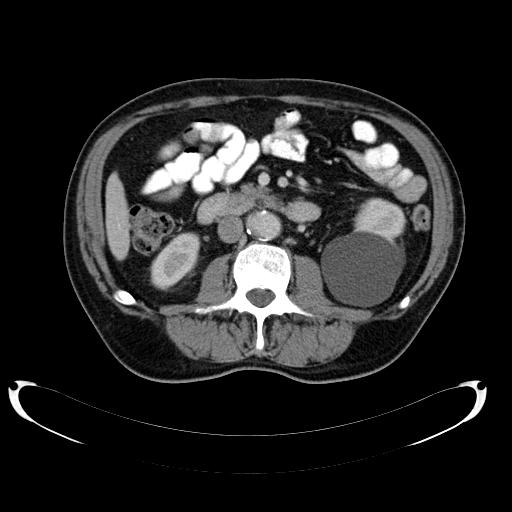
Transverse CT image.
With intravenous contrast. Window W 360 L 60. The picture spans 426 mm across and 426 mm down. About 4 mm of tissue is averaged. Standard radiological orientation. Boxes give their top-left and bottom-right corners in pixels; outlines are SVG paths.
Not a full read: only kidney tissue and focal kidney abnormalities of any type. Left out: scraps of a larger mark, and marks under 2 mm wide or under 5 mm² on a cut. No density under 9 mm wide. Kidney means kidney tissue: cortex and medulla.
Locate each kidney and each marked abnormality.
Right kidney tissue: outline M191 233L196 234L199 239V250L196 262L186 276L169 288L162 289L156 286L152 278V267L162 250L175 237L181 234Z, at the level of its lower pole. Left kidney tissue: outline M371 200H381L388 202L396 206L403 213L405 218L404 228L403 231L394 239V242L379 234L372 232L363 230L352 232L356 225L358 216L362 208L368 201Z.
72 x 67 mm focal lesion of the left kidney, outline M359 230L380 234L394 242L395 244L402 243L405 248L407 258L402 274L397 280L392 294L384 302L372 307H353L347 304H343L336 300L327 288L321 270V255L328 243L337 236L343 237Z; average density 5 HU, near water density, hypodense to the adjacent parenchyma (120 HU).